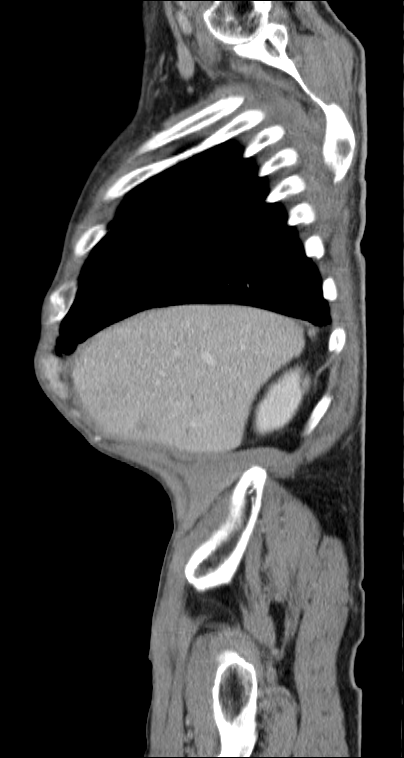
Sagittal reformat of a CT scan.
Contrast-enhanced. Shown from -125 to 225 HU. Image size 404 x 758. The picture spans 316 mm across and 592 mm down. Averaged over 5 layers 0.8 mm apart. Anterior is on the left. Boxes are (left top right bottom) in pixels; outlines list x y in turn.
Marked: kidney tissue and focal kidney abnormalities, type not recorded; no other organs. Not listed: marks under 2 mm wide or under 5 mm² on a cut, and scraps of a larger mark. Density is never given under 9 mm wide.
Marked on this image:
Right kidney tissue: (252 366 311 436).
No focal abnormality is marked in the right kidney on this image.